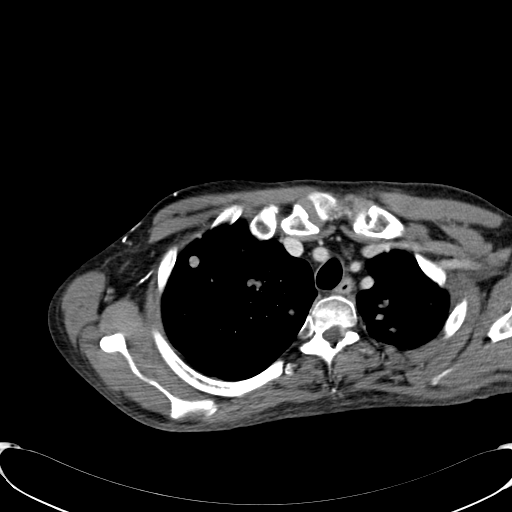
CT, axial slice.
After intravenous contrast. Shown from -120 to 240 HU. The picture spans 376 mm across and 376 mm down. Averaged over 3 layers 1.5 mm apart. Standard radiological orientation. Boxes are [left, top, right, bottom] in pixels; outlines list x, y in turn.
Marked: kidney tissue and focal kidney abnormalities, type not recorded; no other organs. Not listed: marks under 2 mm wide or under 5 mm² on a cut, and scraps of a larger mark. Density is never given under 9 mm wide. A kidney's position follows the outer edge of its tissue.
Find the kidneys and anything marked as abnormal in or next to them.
The slice lies above the level of the kidneys, by about 22 cm; no kidney tissue is cut.